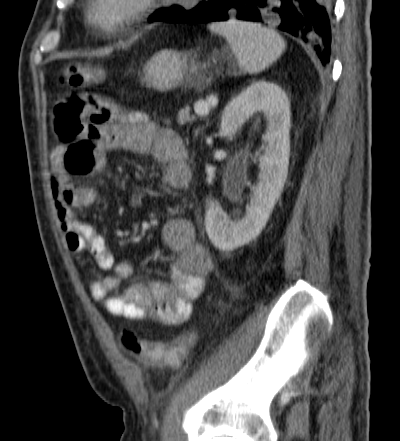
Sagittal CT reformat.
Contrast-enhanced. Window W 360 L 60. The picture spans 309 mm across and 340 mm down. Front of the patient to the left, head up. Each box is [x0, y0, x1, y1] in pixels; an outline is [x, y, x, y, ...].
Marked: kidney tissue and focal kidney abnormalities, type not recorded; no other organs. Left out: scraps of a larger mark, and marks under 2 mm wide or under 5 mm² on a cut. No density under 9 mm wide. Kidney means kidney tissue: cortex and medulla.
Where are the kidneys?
Left kidney tissue: [203, 78, 292, 255].
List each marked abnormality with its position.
The left kidney shows no marked focal lesion here.